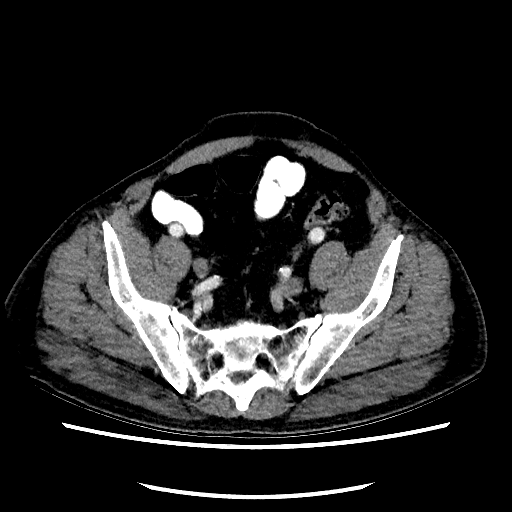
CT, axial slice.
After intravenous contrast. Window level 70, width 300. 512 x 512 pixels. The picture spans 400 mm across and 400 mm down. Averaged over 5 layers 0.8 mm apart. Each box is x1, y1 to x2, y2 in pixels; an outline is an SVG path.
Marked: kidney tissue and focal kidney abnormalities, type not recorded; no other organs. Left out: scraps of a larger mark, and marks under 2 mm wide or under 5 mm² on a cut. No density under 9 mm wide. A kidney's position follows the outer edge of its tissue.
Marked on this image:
No kidney is on this slice, which lies roughly 11 cm below the level of the kidneys.